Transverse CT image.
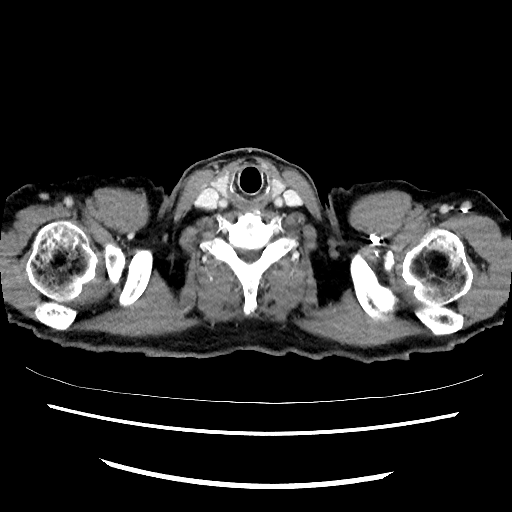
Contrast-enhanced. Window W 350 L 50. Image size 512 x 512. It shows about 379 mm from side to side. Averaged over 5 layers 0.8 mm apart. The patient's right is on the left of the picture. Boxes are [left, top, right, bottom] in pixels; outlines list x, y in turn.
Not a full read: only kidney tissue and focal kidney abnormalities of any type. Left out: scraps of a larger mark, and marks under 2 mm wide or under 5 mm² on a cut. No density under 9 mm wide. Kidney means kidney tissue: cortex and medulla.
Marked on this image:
This slice is roughly 31 cm above the level of the kidneys and shows no kidney.